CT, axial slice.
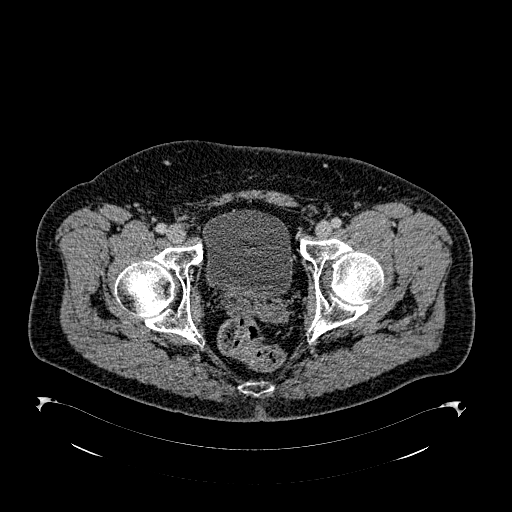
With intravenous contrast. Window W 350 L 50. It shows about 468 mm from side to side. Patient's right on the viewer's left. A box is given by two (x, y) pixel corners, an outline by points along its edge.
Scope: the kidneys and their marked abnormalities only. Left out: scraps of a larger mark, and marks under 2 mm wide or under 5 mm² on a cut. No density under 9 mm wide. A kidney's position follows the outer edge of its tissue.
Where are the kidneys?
This slice is about 21 cm below the level of the kidneys and shows no kidney.
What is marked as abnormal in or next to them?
None.